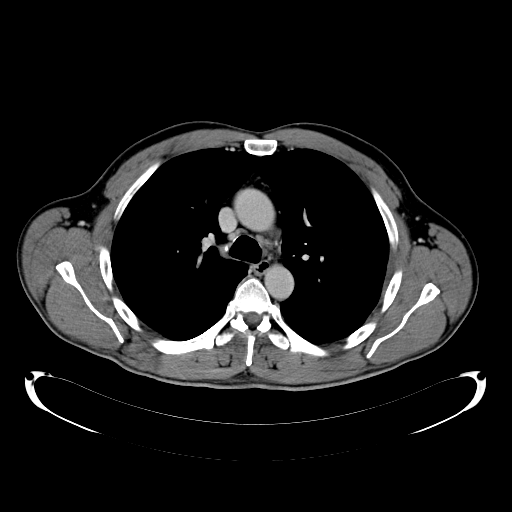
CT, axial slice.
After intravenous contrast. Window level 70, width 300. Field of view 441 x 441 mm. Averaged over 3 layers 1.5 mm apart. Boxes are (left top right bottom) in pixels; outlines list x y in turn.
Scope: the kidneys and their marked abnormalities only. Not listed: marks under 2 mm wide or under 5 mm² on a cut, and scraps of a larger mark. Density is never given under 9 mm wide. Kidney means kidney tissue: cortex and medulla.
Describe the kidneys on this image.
The slice lies above the level of the kidneys, by about 20 cm; no kidney tissue is cut.